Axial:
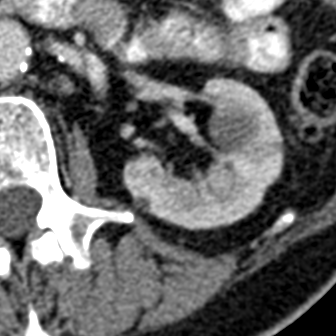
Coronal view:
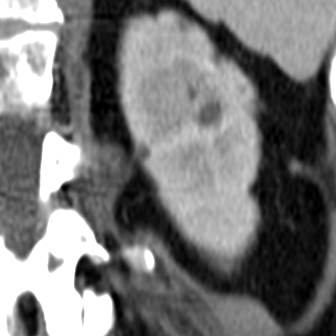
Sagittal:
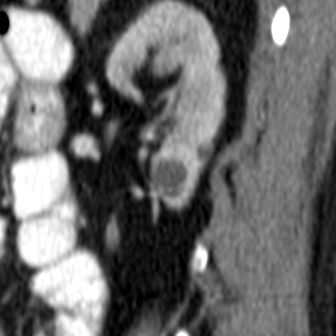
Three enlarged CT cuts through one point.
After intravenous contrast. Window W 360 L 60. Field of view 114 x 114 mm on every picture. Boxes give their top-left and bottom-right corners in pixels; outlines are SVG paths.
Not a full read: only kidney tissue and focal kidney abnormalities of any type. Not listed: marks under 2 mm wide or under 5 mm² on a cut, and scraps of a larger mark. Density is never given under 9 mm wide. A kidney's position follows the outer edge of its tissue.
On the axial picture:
Left kidney tissue: outline M212 80H234L236 82H243L267 104L273 112L285 141V165L275 183L270 186L263 201L259 203L245 219L235 221L233 225L227 227H209L207 229H191L189 227L171 225L157 219L149 213L150 202L145 197H133L128 192L122 180V170L127 163L137 157H153L160 162L165 171H173L181 177H185L190 173L191 169L202 173L208 170L212 161L215 145L221 149L240 151L256 133L258 128L257 124L253 119L248 117H232L228 115L212 116V111L202 99L204 88L208 82Z, at the level of its middle third.
Lesion of the left kidney, medial part, 7 x 5 mm, at x1=132 y1=195 x2=152 y2=215.
The left kidney has a lesion of 17 x 13 mm, anterior part, outline M216 115L249 117L256 121L258 129L252 140L241 151L220 149L208 133V124L210 122V118Z; mean about 30 HU, darker than the nearby kidney tissue (about 110 HU).
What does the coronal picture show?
Left kidney x1=118 y1=7 x2=262 y2=263.
- Lesion of the left kidney, medial middle third, 7 x 5 mm, at x1=132 y1=141 x2=152 y2=165.
- Lesion of the left kidney, at x1=178 y1=13 x2=191 y2=29; only its edge is cut here.
- Lesion of the left kidney, middle third, 11 x 8 mm, outline M210 96L217 98L221 102L222 114L218 124L215 126H202L198 124L200 109L207 101L208 97Z.
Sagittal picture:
Left kidney tissue: outline M161 0H180L192 10H197L201 13L212 29L214 38L217 42L219 64L225 84L224 109L214 142L199 146L197 153L201 168L196 178L194 190L189 202L178 209L170 207L164 200V195L176 196L181 192L186 178V173L182 164L178 161L163 158L158 161L155 158L165 141L170 118L176 103V92L179 84L178 75L176 73L162 72L151 59L133 81V88L135 91L134 99L114 90L106 76L110 55L118 42L145 10L155 2Z.
- The left kidney has a lesion of 14 x 13 mm, outline M161 158L180 161L186 171L187 177L183 186V190L178 196H167L163 193L154 192L152 190L153 184L151 172L158 160Z.
- The left kidney has a lesion of 7 x 5 mm, at x1=195 y1=142 x2=213 y2=165.
The lesion at x1=132 y1=195 x2=152 y2=215 (axial), x1=132 y1=141 x2=152 y2=165 (coronal) and x1=195 y1=142 x2=213 y2=165 (sagittal) is one and the same: left kidney, medial middle third, 5 x 5 x 7 mm (transverse x AP x craniocaudal).